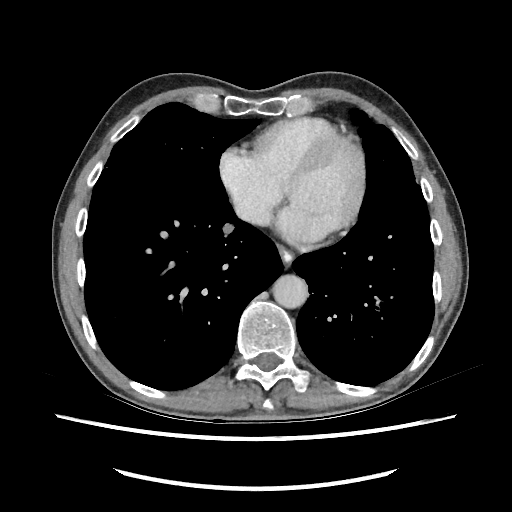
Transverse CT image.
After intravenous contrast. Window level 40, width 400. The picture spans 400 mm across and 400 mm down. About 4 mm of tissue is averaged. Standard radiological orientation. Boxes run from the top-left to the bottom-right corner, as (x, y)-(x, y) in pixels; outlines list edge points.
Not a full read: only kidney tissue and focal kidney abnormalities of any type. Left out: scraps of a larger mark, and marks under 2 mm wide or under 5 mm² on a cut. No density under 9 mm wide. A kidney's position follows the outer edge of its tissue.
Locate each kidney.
The slice lies above the level of the kidneys, by roughly 6 cm; no kidney tissue is cut.
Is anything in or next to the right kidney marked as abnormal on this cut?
No.
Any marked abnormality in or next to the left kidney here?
No.